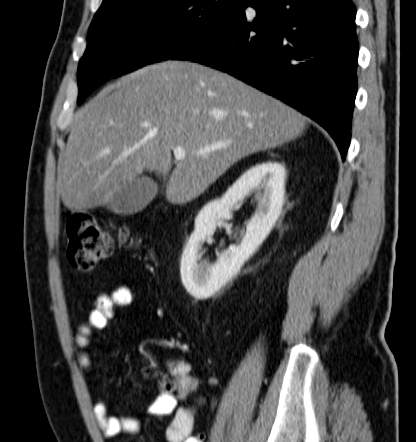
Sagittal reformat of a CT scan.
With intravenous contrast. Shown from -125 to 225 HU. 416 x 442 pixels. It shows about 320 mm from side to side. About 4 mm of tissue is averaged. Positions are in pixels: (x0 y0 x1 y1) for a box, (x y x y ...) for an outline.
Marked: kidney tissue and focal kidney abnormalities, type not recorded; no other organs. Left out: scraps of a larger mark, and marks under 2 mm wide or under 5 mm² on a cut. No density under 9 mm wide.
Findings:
Right kidney tissue: outline (264 162 279 162 281 164 284 164 286 174 285 198 278 220 273 225 269 235 260 247 246 262 245 265 223 286 221 290 211 298 194 298 186 290 181 280 180 260 183 254 185 244 194 229 196 216 204 205 210 201 221 197 226 192 227 189 251 166 261 164).
| Finding and side | Description | Size on this cut | Attenuation | Position |
|---|---|---|---|---|
| lesion, right kidney | posterior part | 6 x 4 mm | - | (259 206 269 214) |